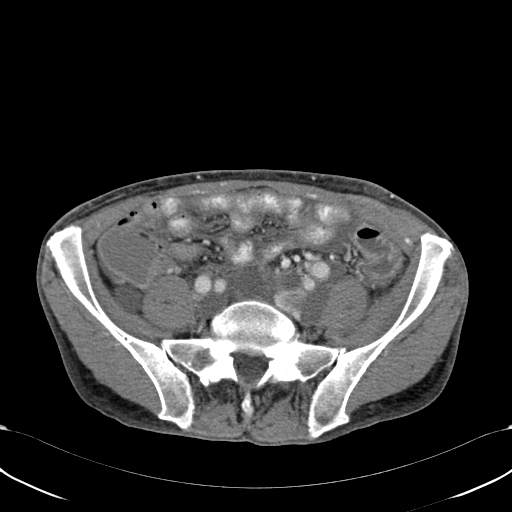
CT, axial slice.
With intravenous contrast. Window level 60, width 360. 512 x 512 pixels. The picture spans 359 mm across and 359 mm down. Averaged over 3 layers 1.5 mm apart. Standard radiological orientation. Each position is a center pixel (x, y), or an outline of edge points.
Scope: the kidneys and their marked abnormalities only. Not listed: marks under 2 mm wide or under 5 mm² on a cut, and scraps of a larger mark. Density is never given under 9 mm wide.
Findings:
No kidney is on this slice, which lies about 5 cm below the level of the kidney.